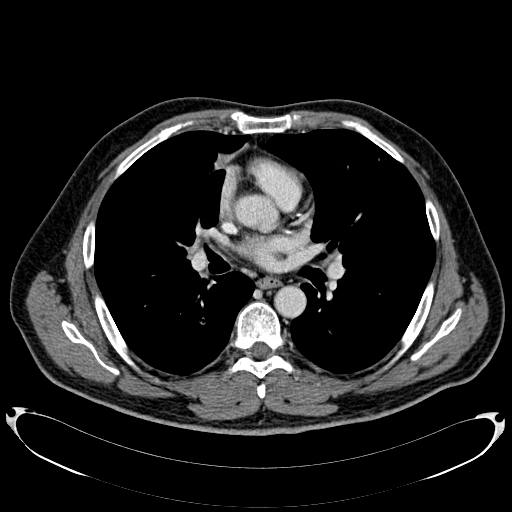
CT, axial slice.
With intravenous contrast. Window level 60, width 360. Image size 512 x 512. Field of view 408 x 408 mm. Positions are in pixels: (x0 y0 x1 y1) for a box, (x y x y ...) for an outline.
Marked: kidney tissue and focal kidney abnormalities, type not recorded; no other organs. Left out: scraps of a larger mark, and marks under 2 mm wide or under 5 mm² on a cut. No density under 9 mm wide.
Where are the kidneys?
No kidney is on this slice, which lies about 17 cm above the level of the kidneys.
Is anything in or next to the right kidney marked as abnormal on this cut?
No.
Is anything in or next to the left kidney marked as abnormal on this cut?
No.